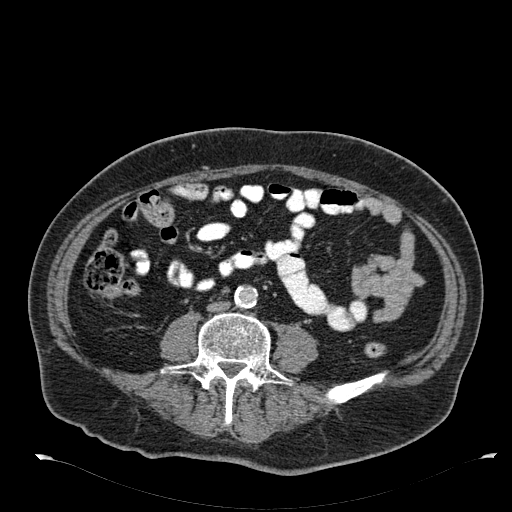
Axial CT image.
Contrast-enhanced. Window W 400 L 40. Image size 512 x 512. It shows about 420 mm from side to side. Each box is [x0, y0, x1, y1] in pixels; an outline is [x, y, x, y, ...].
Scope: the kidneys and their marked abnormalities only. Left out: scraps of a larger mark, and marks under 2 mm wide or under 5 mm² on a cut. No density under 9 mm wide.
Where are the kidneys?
This slice is about 3 cm below the level of the kidneys and shows no kidney.
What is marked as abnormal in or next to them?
None.